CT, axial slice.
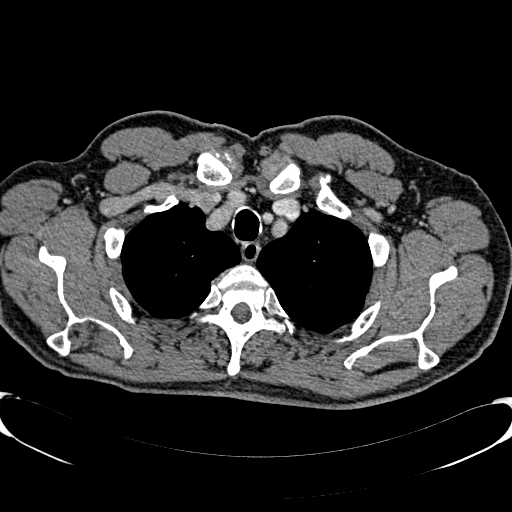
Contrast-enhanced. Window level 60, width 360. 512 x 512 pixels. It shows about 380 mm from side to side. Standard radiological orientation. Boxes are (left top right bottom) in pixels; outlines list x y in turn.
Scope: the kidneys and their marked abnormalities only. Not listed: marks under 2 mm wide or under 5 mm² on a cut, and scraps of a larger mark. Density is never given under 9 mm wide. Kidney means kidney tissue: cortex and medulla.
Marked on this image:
The slice lies above the level of the kidneys, by about 25 cm; no kidney tissue is cut.